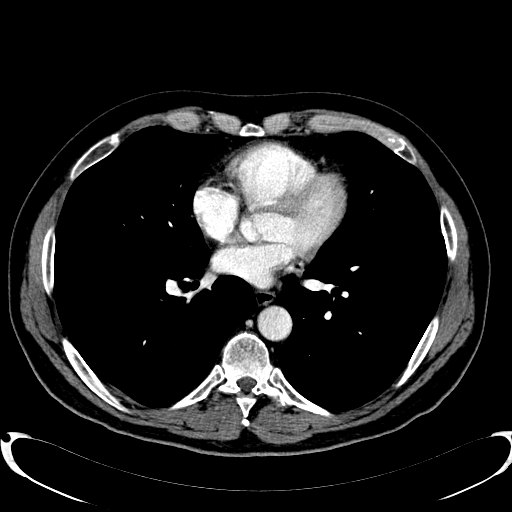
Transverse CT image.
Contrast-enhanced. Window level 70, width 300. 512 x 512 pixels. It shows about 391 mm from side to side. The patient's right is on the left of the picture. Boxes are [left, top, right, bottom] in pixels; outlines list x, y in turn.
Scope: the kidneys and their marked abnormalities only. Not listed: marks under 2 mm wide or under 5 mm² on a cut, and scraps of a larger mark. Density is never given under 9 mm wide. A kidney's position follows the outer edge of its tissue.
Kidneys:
This slice is roughly 13 cm above the level of the kidney and shows no kidney.